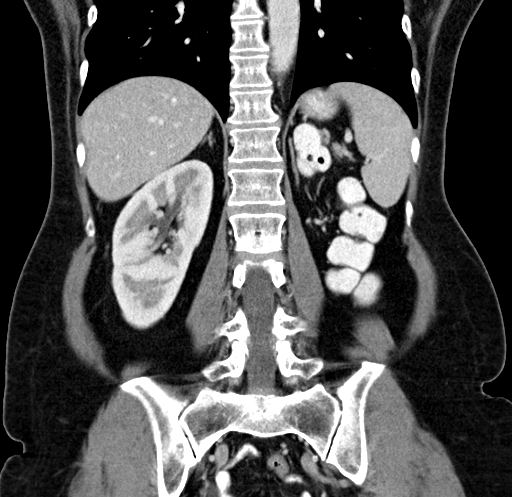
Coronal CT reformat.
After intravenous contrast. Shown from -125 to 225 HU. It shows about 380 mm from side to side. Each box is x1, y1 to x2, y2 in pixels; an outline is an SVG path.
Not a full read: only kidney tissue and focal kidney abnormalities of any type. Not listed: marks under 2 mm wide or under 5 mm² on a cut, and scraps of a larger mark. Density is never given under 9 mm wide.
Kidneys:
Right kidney tissue: outline M191 160H200L204 162L209 166L213 173V199L205 232L194 252V255L190 261L188 270L185 275L183 285L177 294L171 308L156 324L147 328H138L128 323L123 318L119 310L114 290L111 284V272L113 265V228L119 214L131 197L148 180L171 167Z. The left renal fossa holds no kidney.
The right kidney shows no marked lesion here.